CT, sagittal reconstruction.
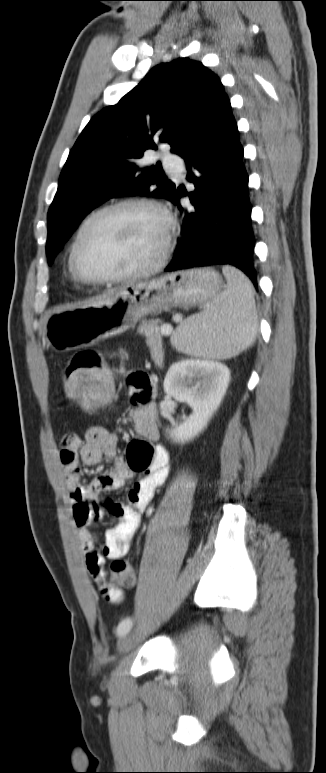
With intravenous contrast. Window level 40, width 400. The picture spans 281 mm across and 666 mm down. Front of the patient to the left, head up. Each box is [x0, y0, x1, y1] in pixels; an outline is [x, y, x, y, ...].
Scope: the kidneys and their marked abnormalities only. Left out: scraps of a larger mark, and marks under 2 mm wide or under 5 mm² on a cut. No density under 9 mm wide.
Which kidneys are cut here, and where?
Left kidney [162, 358, 232, 444].
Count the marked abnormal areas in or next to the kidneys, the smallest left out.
None to list on this cut.